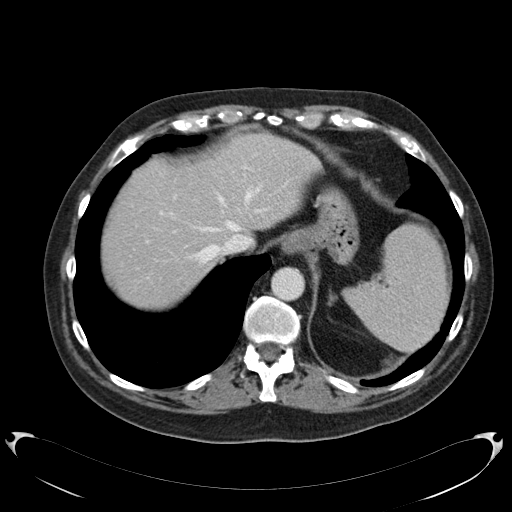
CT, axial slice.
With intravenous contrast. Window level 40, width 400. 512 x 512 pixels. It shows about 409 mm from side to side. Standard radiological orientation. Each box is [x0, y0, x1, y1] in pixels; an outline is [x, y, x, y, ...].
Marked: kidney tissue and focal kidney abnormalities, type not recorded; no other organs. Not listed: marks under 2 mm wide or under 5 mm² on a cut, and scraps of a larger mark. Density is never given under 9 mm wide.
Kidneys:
The slice lies above the level of the kidneys, by less than 3 cm; no kidney tissue is cut.